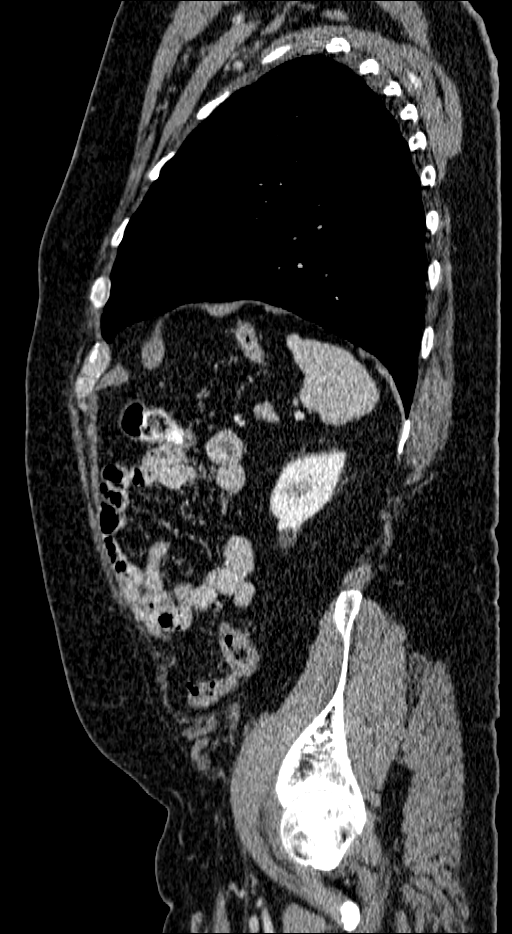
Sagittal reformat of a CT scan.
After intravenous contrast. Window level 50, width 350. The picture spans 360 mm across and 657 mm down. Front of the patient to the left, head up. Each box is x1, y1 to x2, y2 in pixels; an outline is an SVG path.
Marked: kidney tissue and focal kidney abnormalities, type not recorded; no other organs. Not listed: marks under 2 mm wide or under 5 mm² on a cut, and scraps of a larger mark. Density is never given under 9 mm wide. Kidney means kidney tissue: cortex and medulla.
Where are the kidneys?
Left kidney tissue: outline M328 450H343L347 455L346 464L343 468L338 484L334 490L333 496L330 499V501L317 514L308 519L303 524L298 533L289 527L284 529L279 533L277 527V520L274 518L272 511L270 509V496L273 492L274 485L279 478L280 472L286 463L302 454H319L321 452H326Z.
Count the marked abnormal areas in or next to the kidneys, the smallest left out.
One.
- The left kidney has an abnormality of 16 x 13 mm, lower pole, at x1=279 y1=526 x2=298 y2=549; average density 5 HU, close to water in density, hypodense to the adjacent parenchyma (165 HU).